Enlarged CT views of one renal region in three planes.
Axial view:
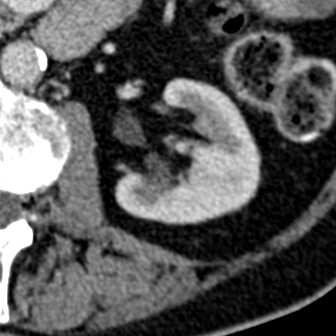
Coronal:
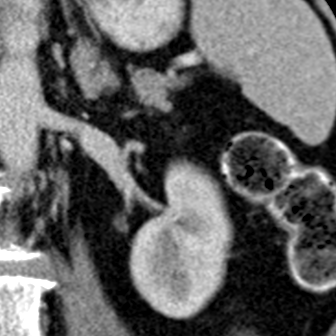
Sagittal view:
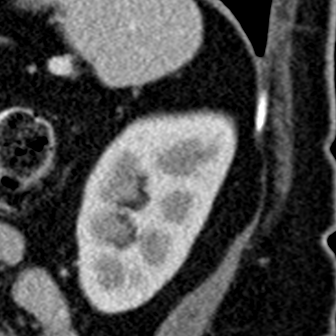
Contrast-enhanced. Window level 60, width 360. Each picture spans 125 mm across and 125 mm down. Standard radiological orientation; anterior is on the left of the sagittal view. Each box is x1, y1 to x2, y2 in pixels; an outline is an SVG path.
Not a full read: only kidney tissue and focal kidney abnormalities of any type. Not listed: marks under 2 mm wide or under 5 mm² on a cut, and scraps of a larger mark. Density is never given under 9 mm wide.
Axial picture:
The left renal parenchyma is at x1=113 y1=76 x2=262 y2=226, at the level of its interpolar region.
No focal abnormality is marked in the left kidney on this image.
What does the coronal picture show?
Left kidney x1=130 y1=160 x2=232 y2=322.
No focal abnormality is marked in the left kidney on this image.
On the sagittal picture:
Left kidney x1=75 y1=107 x2=241 y2=316.
No focal abnormality is recorded in the left kidney on this cut.